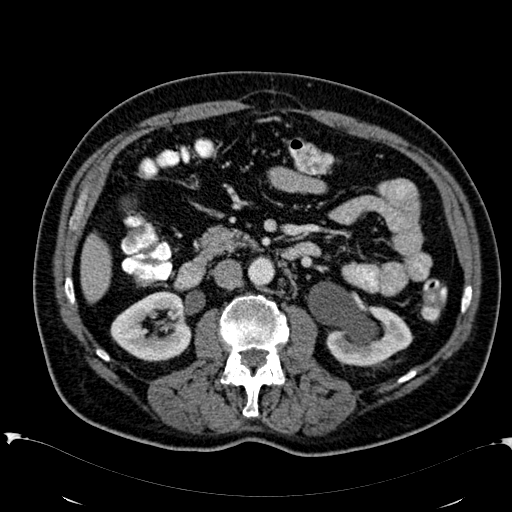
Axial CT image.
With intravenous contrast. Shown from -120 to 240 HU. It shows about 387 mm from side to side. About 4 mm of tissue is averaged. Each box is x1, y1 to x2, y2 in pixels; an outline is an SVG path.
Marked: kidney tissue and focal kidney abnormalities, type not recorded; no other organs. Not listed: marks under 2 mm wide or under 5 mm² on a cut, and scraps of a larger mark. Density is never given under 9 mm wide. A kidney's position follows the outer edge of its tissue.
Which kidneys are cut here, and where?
Right kidney tissue: outline M156 292H170L178 296L181 299V311L180 312L170 308H165L149 314L140 324L146 331L145 335L148 337H157L159 339L167 337L173 333L177 323L182 320L189 327L191 331V339L185 351L181 354L167 360L146 361L125 351L114 339L111 332V325L114 320L128 308L148 296L155 294Z. Left kidney tissue: outline M372 306L388 309L404 320L411 333L412 341L410 345L403 351L375 365H350L340 362L332 355L327 346L328 337L332 332H343L350 343L358 346L372 343L387 333L386 327L367 312Z.
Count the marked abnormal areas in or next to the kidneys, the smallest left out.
None.
No focal abnormality is marked in either kidney on this image.